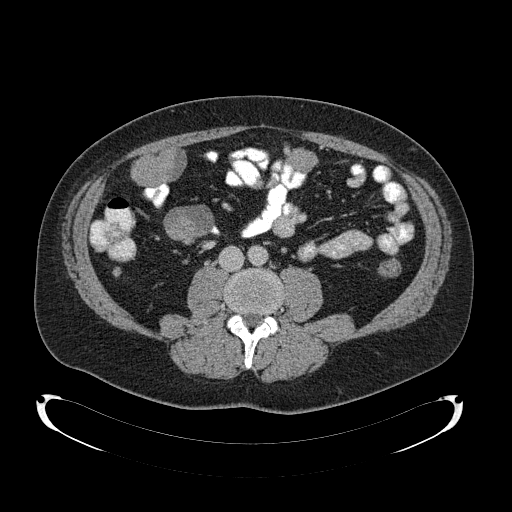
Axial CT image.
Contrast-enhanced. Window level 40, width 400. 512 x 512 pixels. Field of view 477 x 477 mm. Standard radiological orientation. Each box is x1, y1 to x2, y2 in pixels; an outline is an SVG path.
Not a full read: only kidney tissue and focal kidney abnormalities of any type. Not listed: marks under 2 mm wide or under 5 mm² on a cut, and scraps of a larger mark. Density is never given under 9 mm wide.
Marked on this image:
The slice lies below the level of the kidneys, by less than 3 cm; no kidney tissue is cut.